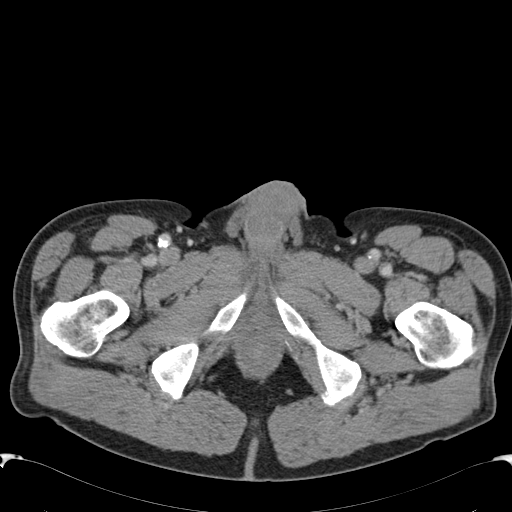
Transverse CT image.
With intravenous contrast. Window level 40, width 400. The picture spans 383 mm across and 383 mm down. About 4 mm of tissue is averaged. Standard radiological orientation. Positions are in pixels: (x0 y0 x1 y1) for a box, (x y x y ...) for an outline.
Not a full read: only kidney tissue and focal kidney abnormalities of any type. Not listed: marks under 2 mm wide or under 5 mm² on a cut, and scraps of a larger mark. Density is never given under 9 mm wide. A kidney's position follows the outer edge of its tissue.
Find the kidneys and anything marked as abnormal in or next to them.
No kidney is on this slice, which lies about 22 cm below the level of the kidneys.